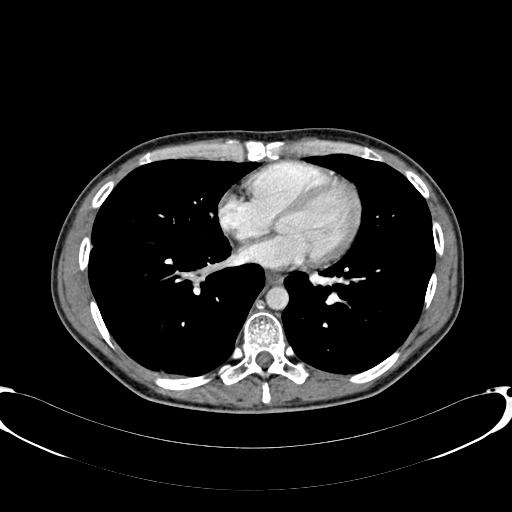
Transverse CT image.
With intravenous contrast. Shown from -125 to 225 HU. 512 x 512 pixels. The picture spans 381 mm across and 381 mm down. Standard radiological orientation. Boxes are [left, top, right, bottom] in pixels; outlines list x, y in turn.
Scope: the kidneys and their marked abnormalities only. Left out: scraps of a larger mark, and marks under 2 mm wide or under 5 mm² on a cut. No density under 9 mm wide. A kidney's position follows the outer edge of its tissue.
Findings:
The slice lies above the level of the kidneys, by roughly 9 cm; no kidney tissue is cut.